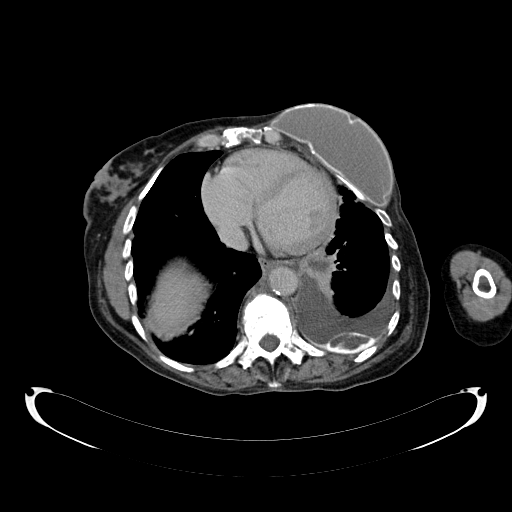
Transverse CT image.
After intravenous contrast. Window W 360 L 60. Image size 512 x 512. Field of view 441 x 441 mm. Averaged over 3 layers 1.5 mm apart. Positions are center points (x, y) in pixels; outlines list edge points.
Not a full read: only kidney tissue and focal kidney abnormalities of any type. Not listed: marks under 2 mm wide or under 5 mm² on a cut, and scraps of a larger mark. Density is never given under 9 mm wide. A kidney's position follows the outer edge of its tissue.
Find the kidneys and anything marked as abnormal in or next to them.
No kidney is on this slice, which lies roughly 4 cm above the level of the kidneys.